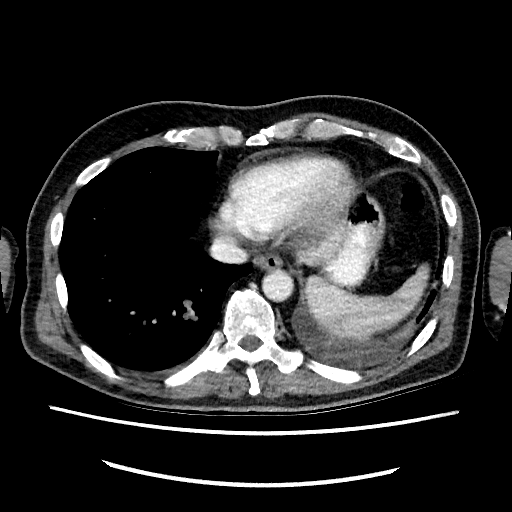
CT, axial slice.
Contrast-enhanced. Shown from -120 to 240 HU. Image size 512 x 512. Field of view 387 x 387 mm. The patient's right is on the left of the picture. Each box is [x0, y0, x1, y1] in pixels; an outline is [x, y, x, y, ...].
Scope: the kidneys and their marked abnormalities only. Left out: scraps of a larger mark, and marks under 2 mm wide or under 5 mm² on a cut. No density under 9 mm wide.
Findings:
The slice lies above the level of the kidney, by about 6 cm; no kidney tissue is cut.